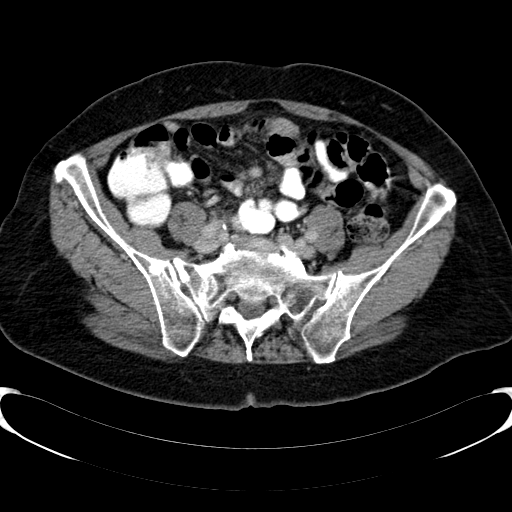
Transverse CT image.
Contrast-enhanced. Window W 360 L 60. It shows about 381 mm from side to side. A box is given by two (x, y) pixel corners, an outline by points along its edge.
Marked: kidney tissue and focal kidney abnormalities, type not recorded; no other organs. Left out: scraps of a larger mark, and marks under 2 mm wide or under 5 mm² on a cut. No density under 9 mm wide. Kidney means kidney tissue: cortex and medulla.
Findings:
The slice lies below the level of the kidneys, by roughly 4 cm; no kidney tissue is cut.